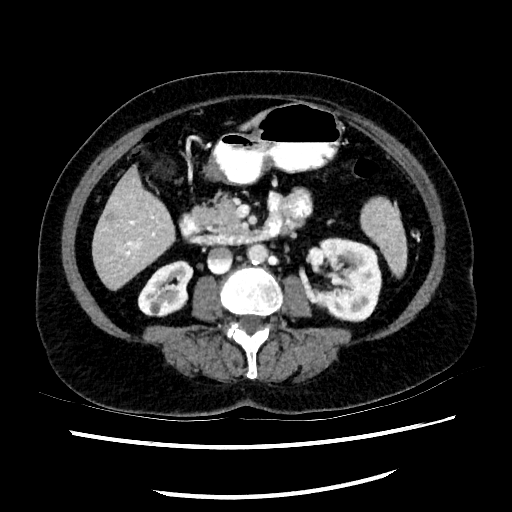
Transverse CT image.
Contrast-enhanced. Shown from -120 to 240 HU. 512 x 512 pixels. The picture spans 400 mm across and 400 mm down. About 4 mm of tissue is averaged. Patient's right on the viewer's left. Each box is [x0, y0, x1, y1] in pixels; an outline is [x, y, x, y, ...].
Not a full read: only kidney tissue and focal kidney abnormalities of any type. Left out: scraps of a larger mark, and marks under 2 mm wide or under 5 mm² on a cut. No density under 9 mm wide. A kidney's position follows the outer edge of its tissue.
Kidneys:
Right kidney tissue: outline [179, 261, 188, 263, 194, 270, 193, 276, 186, 284, 186, 291, 188, 294, 186, 302, 175, 311, 159, 316, 157, 315, 160, 310, 161, 306, 156, 302, 152, 302, 150, 309, 155, 316, 146, 315, 140, 309, 139, 294, 158, 270, 167, 265], cut through its lower pole. Left kidney [316, 237, 383, 323], at the level of its interpolar region.
| Finding and side | Description | Size on this cut | Attenuation | Position |
|---|---|---|---|---|
| focal abnormality, right kidney | posterolateral part | 10 by 9 mm | - | [149, 301, 162, 315] |
No focal abnormality is recorded in the left kidney on this cut.